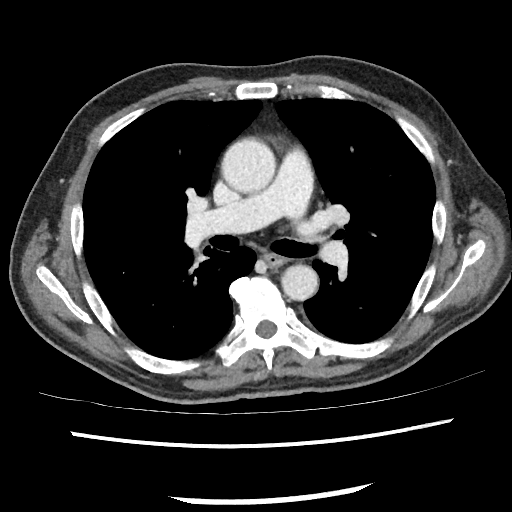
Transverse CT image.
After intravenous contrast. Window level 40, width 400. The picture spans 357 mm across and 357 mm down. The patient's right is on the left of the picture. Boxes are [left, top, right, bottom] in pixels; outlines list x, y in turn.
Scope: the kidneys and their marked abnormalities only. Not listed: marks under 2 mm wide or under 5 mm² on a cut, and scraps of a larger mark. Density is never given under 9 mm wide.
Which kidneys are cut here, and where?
The slice lies above the level of the kidneys, by about 14 cm; no kidney tissue is cut.
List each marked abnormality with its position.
None.